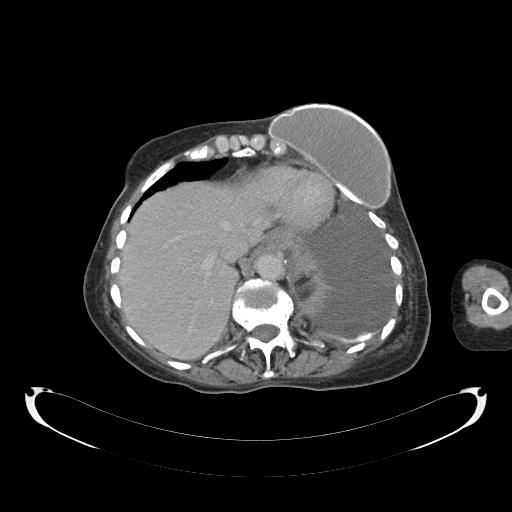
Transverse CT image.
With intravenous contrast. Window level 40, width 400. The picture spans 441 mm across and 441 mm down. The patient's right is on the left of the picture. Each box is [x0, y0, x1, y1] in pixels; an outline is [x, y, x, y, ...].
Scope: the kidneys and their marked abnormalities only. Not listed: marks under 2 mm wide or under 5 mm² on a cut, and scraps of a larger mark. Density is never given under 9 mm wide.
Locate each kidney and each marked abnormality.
No kidney is on this slice, which lies less than 3 cm above the level of the kidneys.